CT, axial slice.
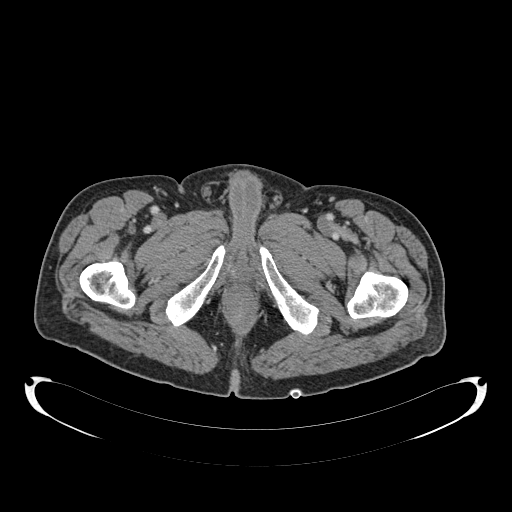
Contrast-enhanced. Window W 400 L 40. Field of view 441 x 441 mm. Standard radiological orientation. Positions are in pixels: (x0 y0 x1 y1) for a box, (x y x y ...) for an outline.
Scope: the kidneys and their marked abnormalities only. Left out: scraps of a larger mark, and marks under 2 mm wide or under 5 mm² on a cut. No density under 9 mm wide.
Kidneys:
No kidney is on this slice, which lies about 17 cm below the level of the kidneys.